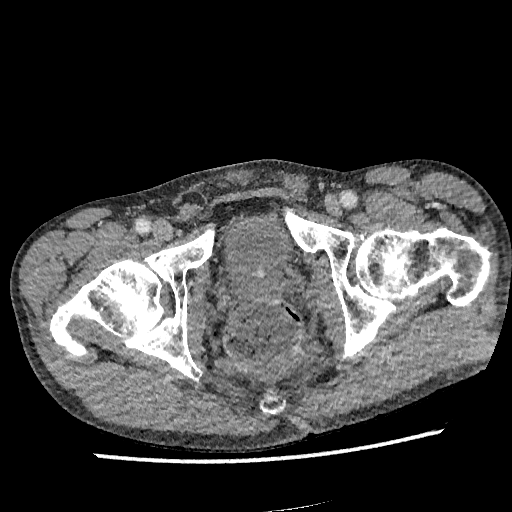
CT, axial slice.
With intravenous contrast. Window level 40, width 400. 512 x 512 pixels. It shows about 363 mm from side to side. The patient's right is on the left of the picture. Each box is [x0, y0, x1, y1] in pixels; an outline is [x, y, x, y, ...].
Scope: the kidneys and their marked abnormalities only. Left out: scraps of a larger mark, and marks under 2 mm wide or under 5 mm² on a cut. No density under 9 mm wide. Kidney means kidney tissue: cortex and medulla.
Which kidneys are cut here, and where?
The slice lies below the level of the kidneys, by roughly 16 cm; no kidney tissue is cut.
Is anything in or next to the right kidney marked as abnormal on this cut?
No.
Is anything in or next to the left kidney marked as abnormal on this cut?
No.